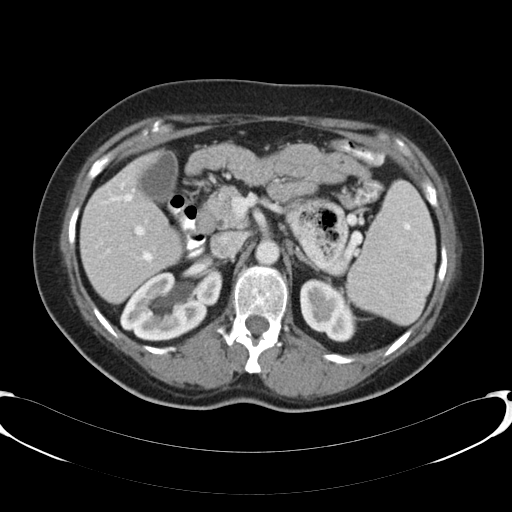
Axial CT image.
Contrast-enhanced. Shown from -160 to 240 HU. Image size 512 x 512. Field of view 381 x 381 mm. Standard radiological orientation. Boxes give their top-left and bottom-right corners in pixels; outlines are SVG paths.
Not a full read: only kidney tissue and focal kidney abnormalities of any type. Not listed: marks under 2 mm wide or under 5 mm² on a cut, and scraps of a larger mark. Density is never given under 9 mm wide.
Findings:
The right renal parenchyma is at x1=118 y1=270 x2=224 y2=342; the slice crosses its middle third. Left kidney tissue: x1=298 y1=279 x2=356 y2=344, at the level of its upper third.
No lesion is recorded in either kidney on this cut.